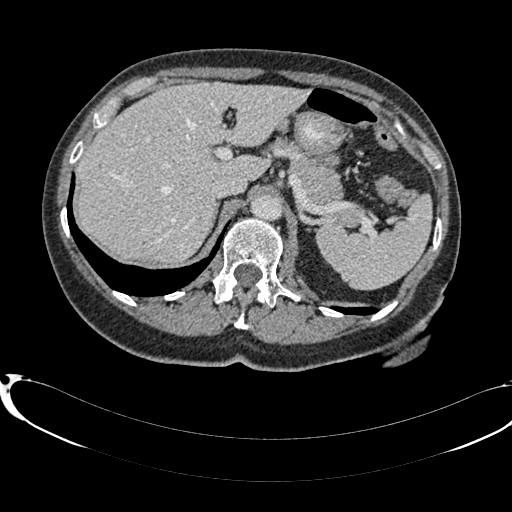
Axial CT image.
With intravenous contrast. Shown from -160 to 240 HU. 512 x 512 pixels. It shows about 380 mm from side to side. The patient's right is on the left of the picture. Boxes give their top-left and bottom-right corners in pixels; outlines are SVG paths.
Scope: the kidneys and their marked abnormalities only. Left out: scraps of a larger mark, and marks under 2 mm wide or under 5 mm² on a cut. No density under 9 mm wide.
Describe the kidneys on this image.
This slice is less than 3 cm above the level of the kidneys and shows no kidney.